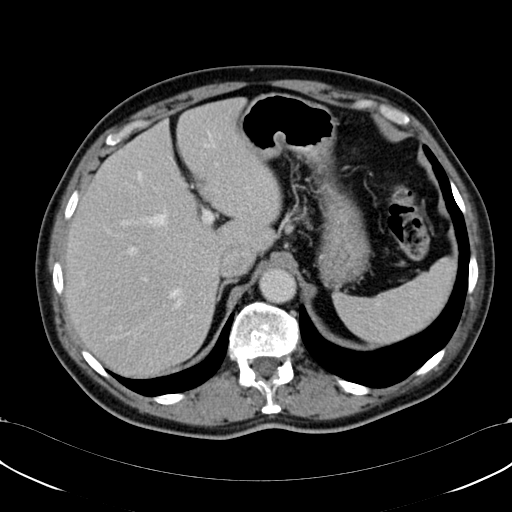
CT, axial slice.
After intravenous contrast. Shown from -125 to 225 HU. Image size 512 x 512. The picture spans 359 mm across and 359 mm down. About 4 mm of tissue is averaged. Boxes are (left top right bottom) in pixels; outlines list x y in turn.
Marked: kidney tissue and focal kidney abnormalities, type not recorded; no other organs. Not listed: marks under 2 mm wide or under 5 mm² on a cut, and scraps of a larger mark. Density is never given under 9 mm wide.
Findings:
The slice lies above the level of the kidneys, by roughly 3 cm; no kidney tissue is cut.